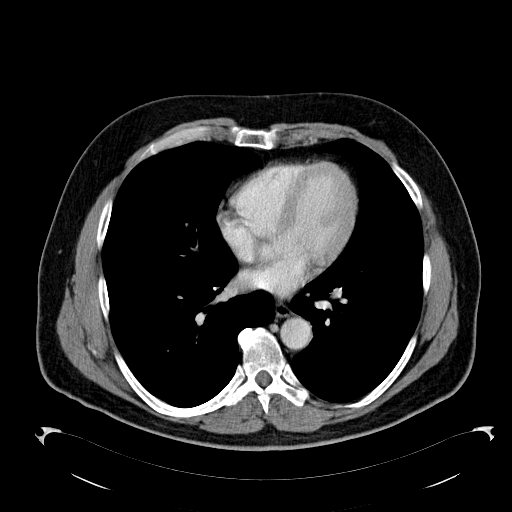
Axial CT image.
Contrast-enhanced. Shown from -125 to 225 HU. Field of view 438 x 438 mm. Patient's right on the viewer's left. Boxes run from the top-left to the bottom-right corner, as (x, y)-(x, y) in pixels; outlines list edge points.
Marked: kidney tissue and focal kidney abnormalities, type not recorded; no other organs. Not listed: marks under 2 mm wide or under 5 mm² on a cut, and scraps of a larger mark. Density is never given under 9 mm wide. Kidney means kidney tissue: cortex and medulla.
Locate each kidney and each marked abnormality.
This slice is roughly 12 cm above the level of the kidneys and shows no kidney.